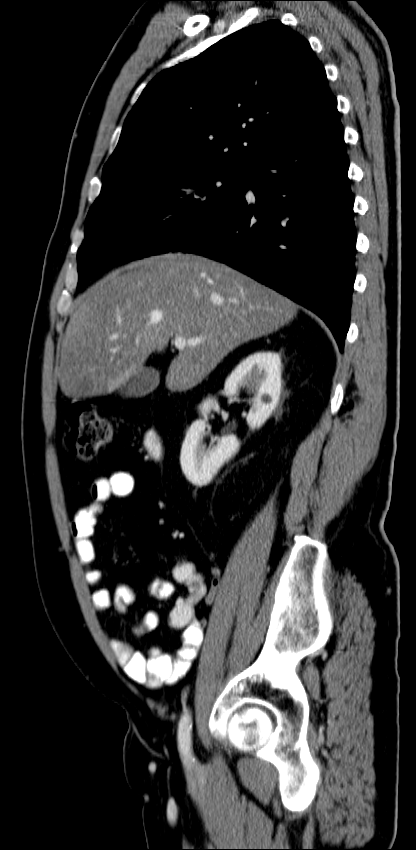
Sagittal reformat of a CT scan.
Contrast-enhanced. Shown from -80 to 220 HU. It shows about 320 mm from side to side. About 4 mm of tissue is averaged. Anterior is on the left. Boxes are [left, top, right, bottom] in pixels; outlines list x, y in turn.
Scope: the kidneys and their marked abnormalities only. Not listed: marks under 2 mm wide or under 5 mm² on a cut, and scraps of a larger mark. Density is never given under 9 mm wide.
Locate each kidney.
Right kidney tissue: in two parts, outline [208, 395, 216, 398, 219, 409, 217, 411, 213, 411, 206, 419, 205, 429, 207, 433, 204, 436, 205, 442, 207, 444, 211, 444, 214, 443, 218, 438, 226, 437, 229, 435, 236, 435, 240, 443, 240, 447, 237, 453, 223, 465, 208, 483, 202, 486, 196, 486, 186, 479, 181, 469, 180, 451, 183, 441, 185, 439, 185, 435, 191, 424, 199, 417, 199, 408, 203, 400] and outline [259, 351, 273, 351, 276, 353, 281, 353, 282, 389, 278, 403, 269, 419, 259, 429, 251, 431, 246, 420, 250, 408, 250, 398, 252, 395, 247, 393, 245, 390, 244, 390, 240, 394, 225, 394, 224, 384, 232, 370, 243, 359].
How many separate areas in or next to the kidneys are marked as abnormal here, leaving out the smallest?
One.
0.9 x 0.8 cm focal lesion of the right kidney, posterior part, at [260, 392, 273, 405].